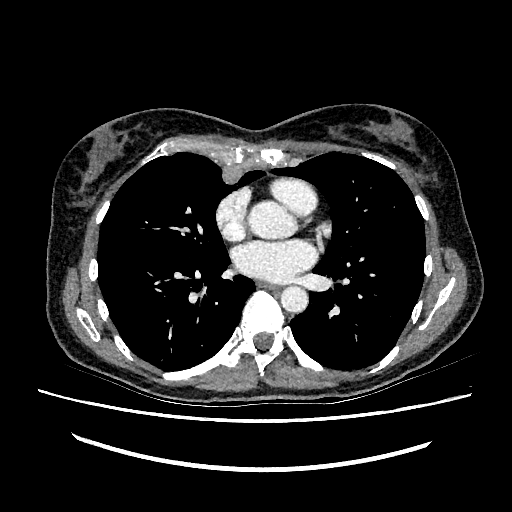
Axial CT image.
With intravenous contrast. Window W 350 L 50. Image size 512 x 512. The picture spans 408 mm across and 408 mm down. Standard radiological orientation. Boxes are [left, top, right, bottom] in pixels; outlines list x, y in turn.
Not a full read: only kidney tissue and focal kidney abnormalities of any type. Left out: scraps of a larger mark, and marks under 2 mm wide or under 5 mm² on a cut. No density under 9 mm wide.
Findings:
This slice is about 11 cm above the level of the kidneys and shows no kidney.